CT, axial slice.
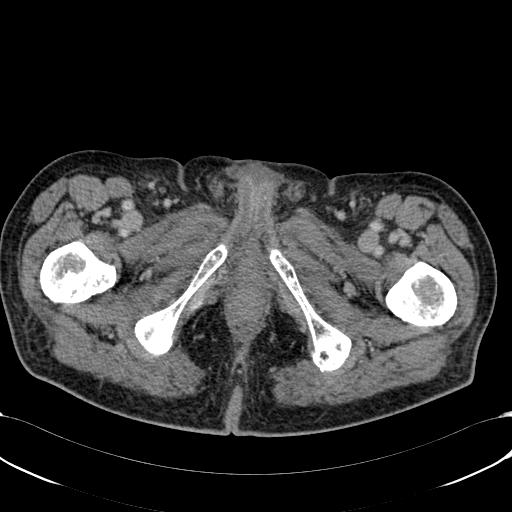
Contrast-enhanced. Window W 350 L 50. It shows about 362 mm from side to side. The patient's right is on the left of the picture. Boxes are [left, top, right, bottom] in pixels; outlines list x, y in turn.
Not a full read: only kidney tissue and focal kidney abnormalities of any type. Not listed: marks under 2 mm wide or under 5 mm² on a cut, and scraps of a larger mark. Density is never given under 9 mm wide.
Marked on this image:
No kidney is on this slice, which lies about 21 cm below the level of the kidneys.